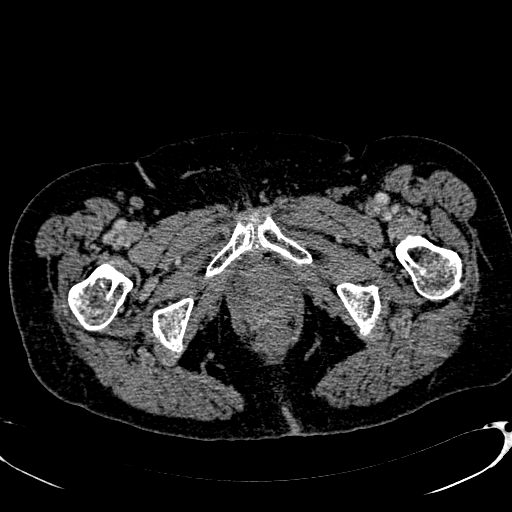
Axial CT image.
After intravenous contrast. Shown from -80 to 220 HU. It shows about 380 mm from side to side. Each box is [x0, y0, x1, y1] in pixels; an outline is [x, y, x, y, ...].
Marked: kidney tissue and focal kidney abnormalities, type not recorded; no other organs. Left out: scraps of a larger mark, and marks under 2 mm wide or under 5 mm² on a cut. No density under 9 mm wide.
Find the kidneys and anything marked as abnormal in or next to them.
The slice lies below the level of the kidneys, by about 17 cm; no kidney tissue is cut.